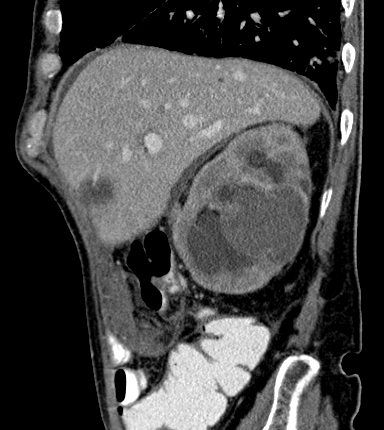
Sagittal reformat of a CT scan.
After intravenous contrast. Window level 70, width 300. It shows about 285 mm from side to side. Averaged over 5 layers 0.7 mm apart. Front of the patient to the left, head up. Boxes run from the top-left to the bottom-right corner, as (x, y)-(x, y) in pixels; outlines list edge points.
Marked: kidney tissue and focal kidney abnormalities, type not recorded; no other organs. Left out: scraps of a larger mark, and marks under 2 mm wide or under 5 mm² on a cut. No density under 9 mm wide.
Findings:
Right kidney tissue: outline (273, 124) (285, 125) (289, 127) (300, 140) (305, 150) (305, 153) (309, 161) (310, 174) (312, 179) (312, 191) (310, 195) (309, 209) (304, 206) (301, 201) (308, 187) (308, 182) (305, 177) (302, 177) (293, 181) (267, 184) (264, 186) (241, 186) (234, 196) (231, 195) (230, 189) (226, 188) (216, 202) (210, 202) (206, 204) (198, 213) (189, 233) (189, 244) (193, 254) (203, 262) (204, 267) (208, 272) (214, 271) (217, 273) (218, 272) (233, 276) (236, 276) (239, 271) (249, 266) (251, 263) (248, 258) (238, 255) (235, 250) (236, 249) (246, 253) (267, 255) (274, 262) (280, 262) (289, 257) (292, 257) (292, 260) (289, 260) (287, 263) (285, 263) (282, 267) (280, 267) (273, 273) (271, 278) (265, 284) (251, 292) (245, 294) (226, 294) (206, 289) (198, 285) (192, 279) (191, 275) (185, 267) (176, 250) (176, 246) (173, 240) (172, 225) (170, 221) (171, 212) (173, 209) (180, 208) (184, 205) (197, 174) (205, 164) (215, 157) (230, 141) (251, 129).
The right kidney has a lesion of 76 x 65 mm, posterior part, outline (301, 177) (307, 178) (308, 188) (301, 200) (309, 214) (304, 221) (301, 247) (290, 258) (281, 262) (273, 262) (266, 255) (244, 253) (234, 249) (232, 243) (221, 234) (221, 217) (214, 209) (222, 201) (230, 200) (239, 186) (262, 186) (271, 183) (292, 181); mean about 30 HU.